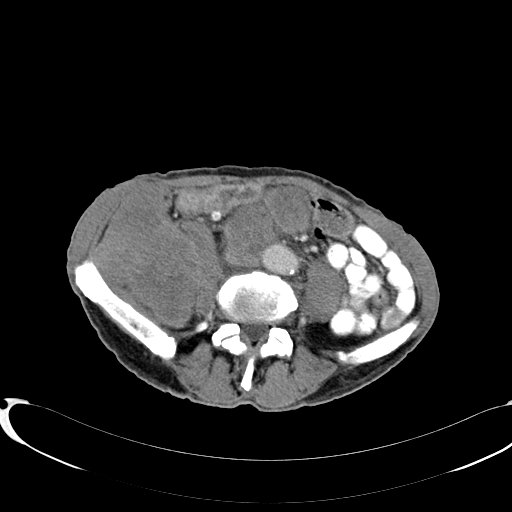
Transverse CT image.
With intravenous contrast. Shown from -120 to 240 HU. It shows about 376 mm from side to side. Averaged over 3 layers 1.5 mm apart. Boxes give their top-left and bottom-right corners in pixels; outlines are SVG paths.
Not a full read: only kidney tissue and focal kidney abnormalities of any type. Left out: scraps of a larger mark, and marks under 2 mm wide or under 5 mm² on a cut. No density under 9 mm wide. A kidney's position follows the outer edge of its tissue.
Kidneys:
The slice lies below the level of the kidneys, by roughly 4 cm; no kidney tissue is cut.